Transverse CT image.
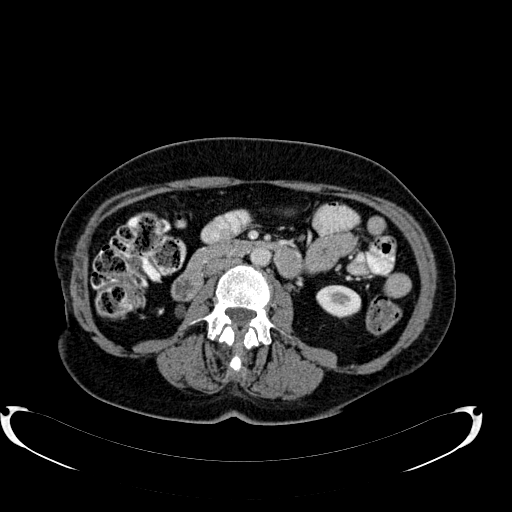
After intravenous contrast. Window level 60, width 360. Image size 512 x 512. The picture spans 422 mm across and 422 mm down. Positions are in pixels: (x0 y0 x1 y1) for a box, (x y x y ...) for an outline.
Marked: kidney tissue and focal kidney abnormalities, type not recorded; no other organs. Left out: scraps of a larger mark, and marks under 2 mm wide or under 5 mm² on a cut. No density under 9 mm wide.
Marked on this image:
The right kidney is not seen on this cut. Left kidney (315 283 364 320), at the level of its lower pole.
No focal lesion is recorded in the left kidney on this cut.